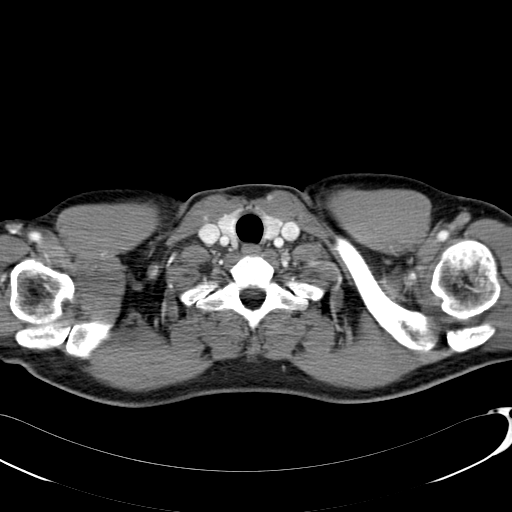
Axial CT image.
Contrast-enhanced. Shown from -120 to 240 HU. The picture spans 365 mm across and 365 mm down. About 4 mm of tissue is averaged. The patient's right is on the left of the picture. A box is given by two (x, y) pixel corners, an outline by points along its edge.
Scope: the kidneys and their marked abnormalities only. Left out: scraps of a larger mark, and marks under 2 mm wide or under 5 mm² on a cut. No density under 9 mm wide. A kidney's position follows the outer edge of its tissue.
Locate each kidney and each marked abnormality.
This slice is roughly 29 cm above the level of the kidneys and shows no kidney.